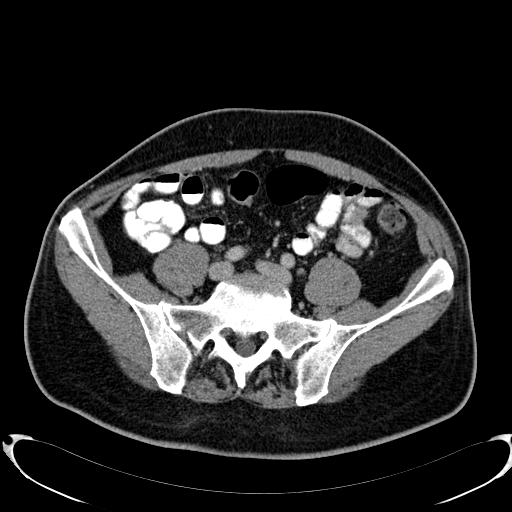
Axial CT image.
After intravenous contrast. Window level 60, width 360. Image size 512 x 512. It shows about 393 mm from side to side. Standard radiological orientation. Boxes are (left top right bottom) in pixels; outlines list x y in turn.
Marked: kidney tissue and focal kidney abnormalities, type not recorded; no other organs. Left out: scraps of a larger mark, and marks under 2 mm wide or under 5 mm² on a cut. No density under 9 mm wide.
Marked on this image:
This slice is roughly 6 cm below the level of the kidneys and shows no kidney.